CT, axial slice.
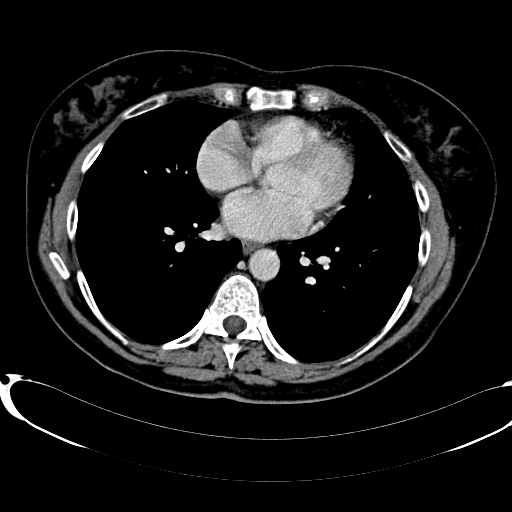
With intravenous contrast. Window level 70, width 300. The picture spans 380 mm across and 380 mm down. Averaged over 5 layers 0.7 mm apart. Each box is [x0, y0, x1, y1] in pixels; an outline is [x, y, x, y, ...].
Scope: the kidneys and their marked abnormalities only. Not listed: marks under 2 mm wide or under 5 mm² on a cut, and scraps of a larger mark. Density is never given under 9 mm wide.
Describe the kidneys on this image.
The slice lies above the level of the kidneys, by roughly 12 cm; no kidney tissue is cut.